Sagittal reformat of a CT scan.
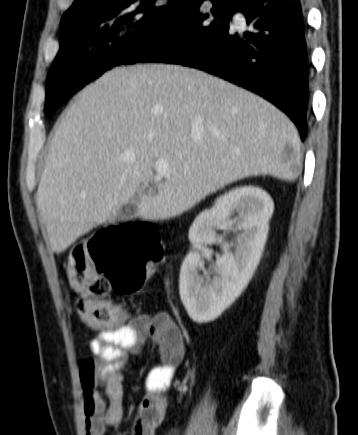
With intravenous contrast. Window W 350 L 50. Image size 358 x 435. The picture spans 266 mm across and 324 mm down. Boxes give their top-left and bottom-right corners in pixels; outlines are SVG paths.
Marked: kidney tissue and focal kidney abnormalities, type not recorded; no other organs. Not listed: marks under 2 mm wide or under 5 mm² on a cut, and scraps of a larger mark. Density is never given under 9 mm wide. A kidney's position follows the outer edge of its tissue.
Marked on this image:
The right renal parenchyma is at x1=177 y1=183 x2=276 y2=325.
The right kidney shows no marked focal abnormality here.